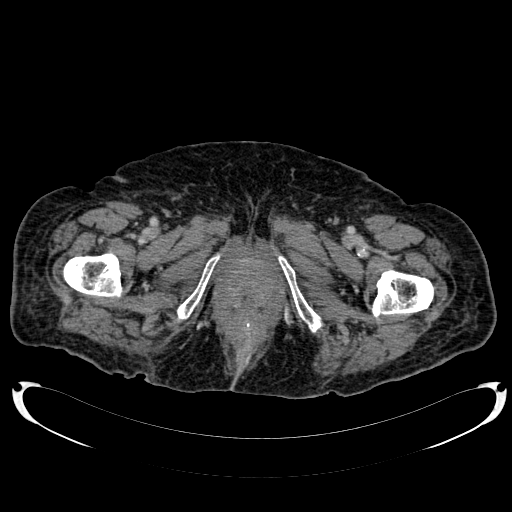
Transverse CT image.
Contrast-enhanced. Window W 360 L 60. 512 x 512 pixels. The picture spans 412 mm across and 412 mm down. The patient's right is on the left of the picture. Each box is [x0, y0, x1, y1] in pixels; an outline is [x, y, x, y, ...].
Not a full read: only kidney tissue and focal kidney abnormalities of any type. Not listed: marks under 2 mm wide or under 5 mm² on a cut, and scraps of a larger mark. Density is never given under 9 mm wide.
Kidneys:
This slice is roughly 21 cm below the level of the kidneys and shows no kidney.